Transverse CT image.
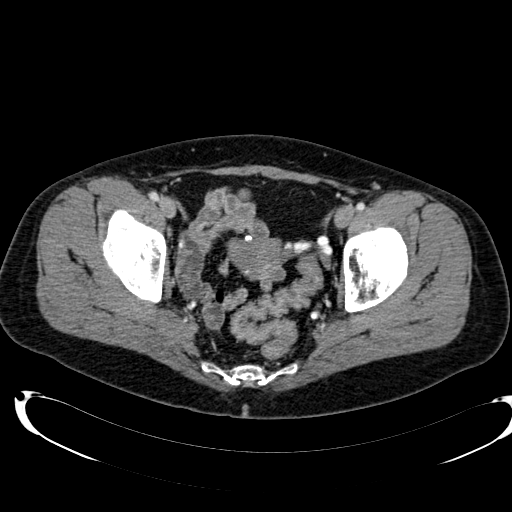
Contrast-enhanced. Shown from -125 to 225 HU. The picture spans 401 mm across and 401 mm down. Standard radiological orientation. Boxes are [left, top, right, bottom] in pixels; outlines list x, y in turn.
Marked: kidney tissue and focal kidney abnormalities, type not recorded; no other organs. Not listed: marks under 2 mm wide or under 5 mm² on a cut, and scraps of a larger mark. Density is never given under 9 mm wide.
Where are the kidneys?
The slice lies below the level of the kidneys, by about 11 cm; no kidney tissue is cut.
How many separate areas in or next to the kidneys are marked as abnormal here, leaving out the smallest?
None.